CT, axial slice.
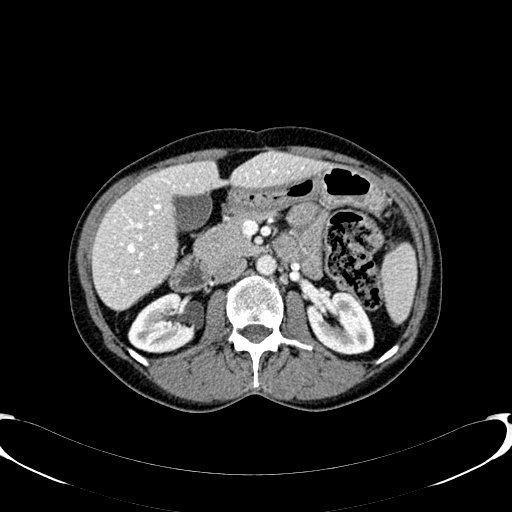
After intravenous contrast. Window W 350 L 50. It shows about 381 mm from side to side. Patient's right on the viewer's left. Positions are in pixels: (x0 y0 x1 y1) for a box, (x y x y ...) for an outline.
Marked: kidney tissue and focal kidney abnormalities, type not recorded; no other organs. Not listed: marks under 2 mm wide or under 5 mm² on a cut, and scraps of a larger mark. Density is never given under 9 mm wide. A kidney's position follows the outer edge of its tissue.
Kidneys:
Right kidney tissue: outline (169 294 179 295 181 299 179 312 175 314 169 314 163 317 161 321 164 323 168 323 172 326 192 328 193 336 184 345 171 351 142 351 135 347 129 339 128 333 130 331 131 325 133 324 137 316 148 305 150 305 161 297 164 297), cut through its mid portion. Left kidney tissue: outline (336 293 347 293 350 296 355 297 361 305 361 307 366 312 368 319 370 320 372 332 374 333 374 347 370 351 363 353 336 352 330 348 325 347 314 335 312 326 310 325 308 313 306 312 306 309 310 305 317 306 323 315 324 319 332 327 341 327 339 319 337 318 337 311 334 309 332 305 332 298), at the level of its mid portion.
No lesion is recorded in either kidney on this cut.